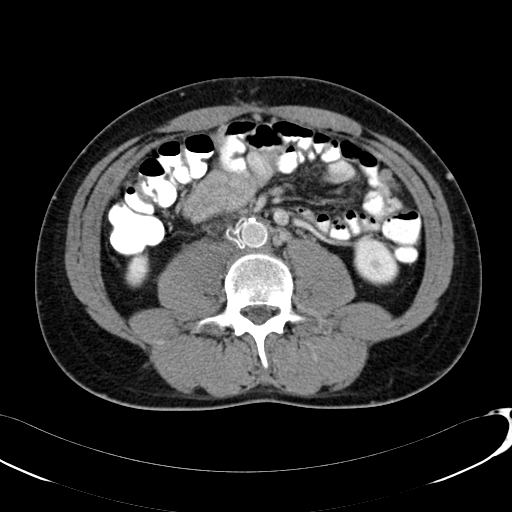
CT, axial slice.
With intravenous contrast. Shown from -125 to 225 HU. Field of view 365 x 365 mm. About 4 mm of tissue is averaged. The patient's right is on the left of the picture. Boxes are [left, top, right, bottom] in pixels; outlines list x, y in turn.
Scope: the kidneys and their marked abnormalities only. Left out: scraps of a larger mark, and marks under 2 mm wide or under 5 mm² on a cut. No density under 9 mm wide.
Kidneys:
Right kidney [126, 253, 151, 288], cut through its lower third. Left kidney tissue: [353, 235, 399, 285]; the slice crosses its lower third.
No focal abnormality is marked in either kidney on this image.